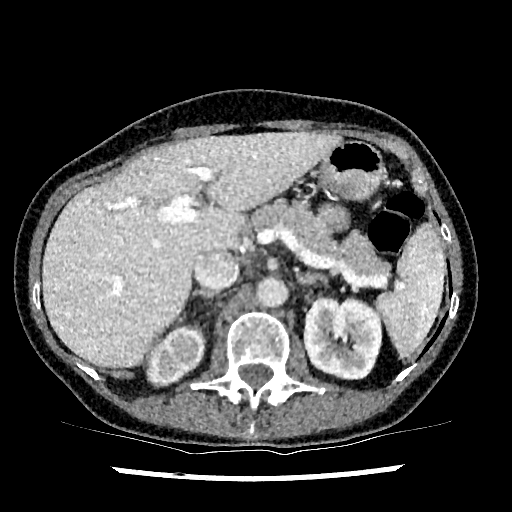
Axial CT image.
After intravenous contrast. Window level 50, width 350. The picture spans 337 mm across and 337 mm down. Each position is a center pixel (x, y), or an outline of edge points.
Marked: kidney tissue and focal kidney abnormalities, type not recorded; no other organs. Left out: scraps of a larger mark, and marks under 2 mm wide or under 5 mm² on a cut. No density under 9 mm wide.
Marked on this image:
Right kidney tissue: outline (182, 328) (185, 328) (186, 330) (194, 330) (201, 333) (202, 338) (205, 341) (205, 353) (204, 357) (202, 358) (202, 362) (193, 371) (186, 374) (181, 380) (177, 381) (176, 383) (168, 384) (167, 386) (156, 386) (149, 380) (149, 375) (147, 374) (147, 369) (149, 368) (150, 354) (156, 346) (167, 338) (169, 334) (171, 334) (173, 331) (181, 330), at the level of its upper third. Left kidney tissue: outline (321, 299) (331, 299) (332, 301) (337, 302) (340, 305) (344, 304) (348, 301) (360, 302) (361, 304) (366, 305) (377, 316) (378, 320) (380, 321) (380, 351) (378, 352) (377, 359) (375, 360) (374, 368) (369, 373) (368, 377) (361, 378) (360, 380) (345, 380) (344, 378) (336, 377) (335, 375) (327, 374) (326, 372) (321, 371) (320, 369) (316, 368) (311, 362) (310, 357) (308, 356) (307, 349) (305, 348) (304, 342) (305, 321) (307, 320) (308, 313) (310, 312) (314, 302) (320, 301).
No abnormality is recorded in either kidney on this cut.